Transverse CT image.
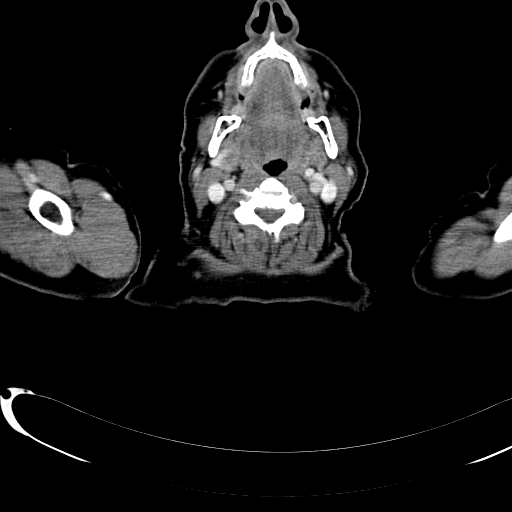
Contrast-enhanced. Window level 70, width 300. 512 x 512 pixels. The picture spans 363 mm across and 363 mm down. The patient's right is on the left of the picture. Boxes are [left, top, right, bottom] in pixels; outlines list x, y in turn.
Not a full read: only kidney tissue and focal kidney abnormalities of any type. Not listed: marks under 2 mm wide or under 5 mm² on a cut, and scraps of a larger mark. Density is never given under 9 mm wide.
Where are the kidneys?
The slice lies above the level of the kidneys, by roughly 31 cm; no kidney tissue is cut.
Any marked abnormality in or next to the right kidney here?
No.
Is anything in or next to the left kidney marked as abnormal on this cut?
No.